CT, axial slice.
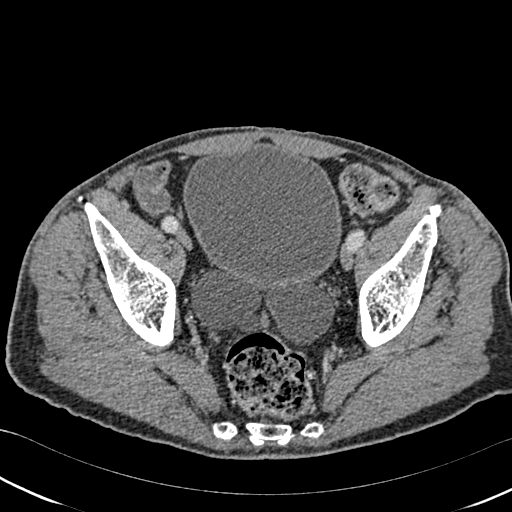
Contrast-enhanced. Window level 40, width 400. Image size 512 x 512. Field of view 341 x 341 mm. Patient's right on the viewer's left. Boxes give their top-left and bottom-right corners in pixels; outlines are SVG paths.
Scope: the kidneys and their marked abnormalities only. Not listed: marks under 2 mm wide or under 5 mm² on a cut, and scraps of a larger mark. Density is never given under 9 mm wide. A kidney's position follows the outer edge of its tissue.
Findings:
No kidney is on this slice, which lies about 14 cm below the level of the kidneys.